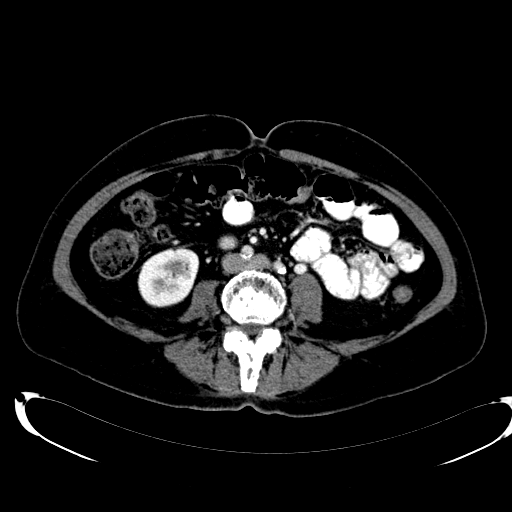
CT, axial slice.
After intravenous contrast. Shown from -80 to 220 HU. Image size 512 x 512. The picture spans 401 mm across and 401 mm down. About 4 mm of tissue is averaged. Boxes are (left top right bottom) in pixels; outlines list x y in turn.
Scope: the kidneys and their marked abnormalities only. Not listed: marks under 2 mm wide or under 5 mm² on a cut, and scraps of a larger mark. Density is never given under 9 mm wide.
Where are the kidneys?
The right renal parenchyma is at (137 247 200 307); the slice crosses its lower pole. The left kidney is not seen on this cut.
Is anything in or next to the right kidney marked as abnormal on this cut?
No. No focal abnormality is marked in the right kidney on this image.
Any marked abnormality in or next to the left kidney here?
No.